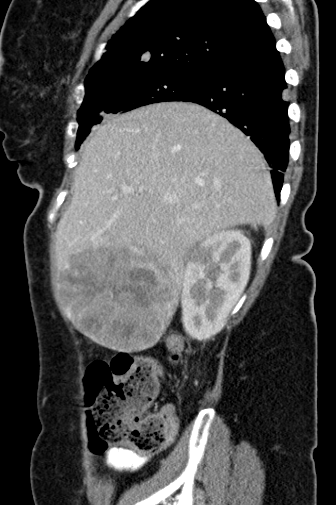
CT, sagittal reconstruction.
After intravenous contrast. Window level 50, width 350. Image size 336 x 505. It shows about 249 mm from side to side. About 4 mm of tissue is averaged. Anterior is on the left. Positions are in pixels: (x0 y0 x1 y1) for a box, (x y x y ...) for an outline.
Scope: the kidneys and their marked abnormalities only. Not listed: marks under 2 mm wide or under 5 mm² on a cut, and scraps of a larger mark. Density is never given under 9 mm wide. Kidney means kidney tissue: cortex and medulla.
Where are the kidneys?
Right kidney tissue: outline (228 230 239 230 249 239 251 243 250 272 248 280 244 291 229 313 224 327 210 339 205 341 198 341 192 339 186 333 182 321 182 289 185 272 187 270 187 265 189 263 205 263 211 259 215 248 198 247 202 241 215 233).
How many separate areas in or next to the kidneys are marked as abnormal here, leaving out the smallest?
Two.
Abnormality of the right kidney, anterior part, 2.4 x 1.3 cm, at (184 246 217 264); attenuation near 70 HU, darker than the nearby kidney tissue (about 115 HU).
Abnormality of the right kidney, posterior part, 0.8 x 0.4 cm, at (241 231 253 239).